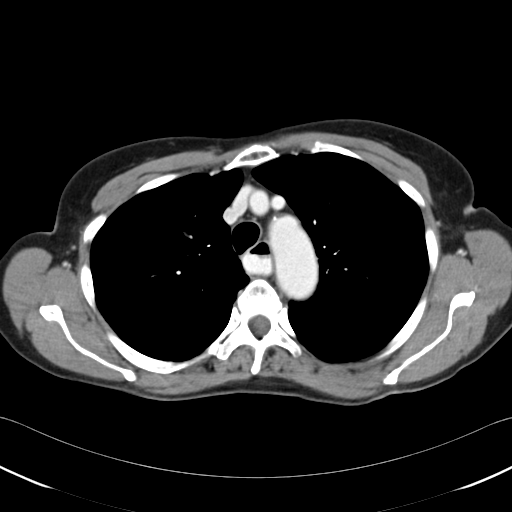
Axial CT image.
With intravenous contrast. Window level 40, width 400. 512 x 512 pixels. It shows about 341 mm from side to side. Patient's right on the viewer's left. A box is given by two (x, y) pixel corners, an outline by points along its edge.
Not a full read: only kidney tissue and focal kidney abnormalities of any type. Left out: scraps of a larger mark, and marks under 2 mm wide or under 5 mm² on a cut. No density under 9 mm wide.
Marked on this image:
No kidney is on this slice, which lies about 17 cm above the level of the kidneys.